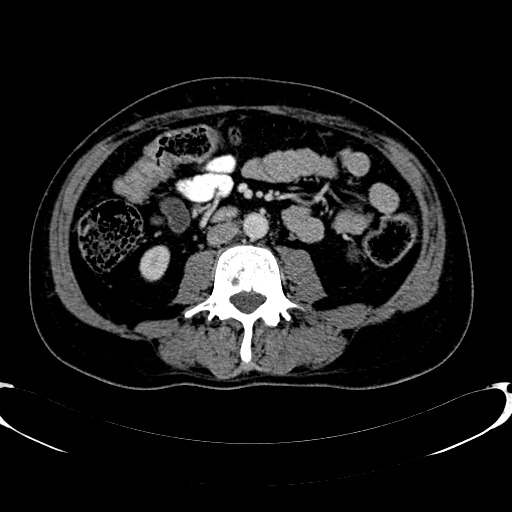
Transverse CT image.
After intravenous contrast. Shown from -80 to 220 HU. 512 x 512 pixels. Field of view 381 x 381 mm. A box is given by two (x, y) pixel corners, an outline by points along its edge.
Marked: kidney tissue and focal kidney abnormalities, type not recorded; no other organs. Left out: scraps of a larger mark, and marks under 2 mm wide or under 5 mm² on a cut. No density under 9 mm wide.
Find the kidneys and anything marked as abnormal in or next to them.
Right kidney tissue: (138, 244)-(171, 284), at the level of its lower third. No left kidney on this image.
The right kidney shows no marked lesion here.